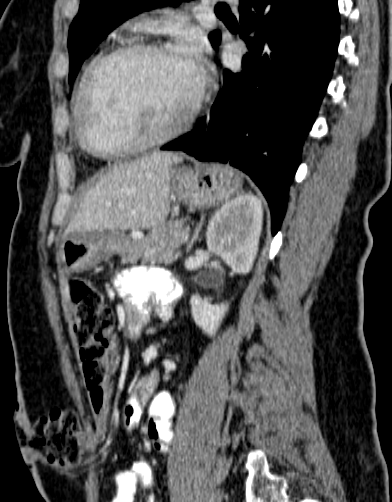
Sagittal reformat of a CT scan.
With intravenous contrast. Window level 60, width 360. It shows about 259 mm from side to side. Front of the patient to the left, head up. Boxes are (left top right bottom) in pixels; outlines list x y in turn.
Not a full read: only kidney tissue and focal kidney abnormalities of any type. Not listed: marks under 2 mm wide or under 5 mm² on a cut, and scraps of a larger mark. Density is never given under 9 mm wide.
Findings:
Left kidney tissue: in two parts, outline (193 296 197 296 203 300 206 300 212 304 230 305 228 313 223 320 223 324 215 332 211 334 206 334 199 327 191 315 190 303) and outline (243 193 253 193 255 195 263 207 263 220 261 226 259 252 254 260 251 270 245 275 241 275 231 268 225 261 218 257 214 252 208 251 206 234 211 219 221 207).
No focal abnormality is marked in the left kidney on this image.